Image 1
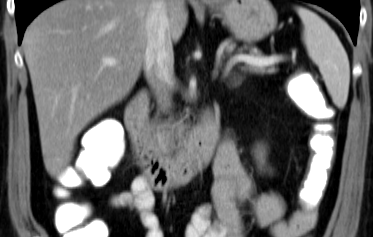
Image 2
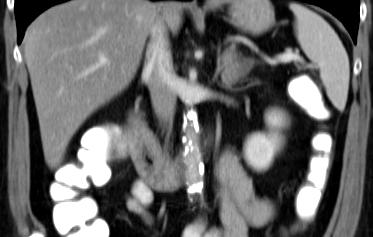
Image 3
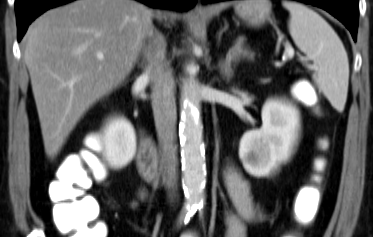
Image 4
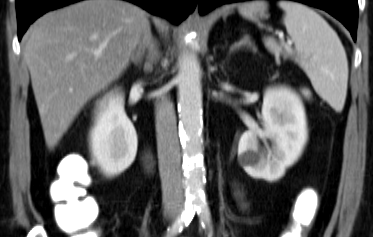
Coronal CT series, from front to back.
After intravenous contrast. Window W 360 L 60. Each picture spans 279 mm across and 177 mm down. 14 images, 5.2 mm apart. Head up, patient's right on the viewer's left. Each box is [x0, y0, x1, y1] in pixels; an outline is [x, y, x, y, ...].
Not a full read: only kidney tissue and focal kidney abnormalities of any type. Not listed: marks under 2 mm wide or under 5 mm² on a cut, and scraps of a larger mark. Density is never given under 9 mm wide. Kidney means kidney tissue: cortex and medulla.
Left kidney: first seen on image 2. The right kidney comes into view on image 2. Image 2: right kidney [112, 132, 132, 158] and left kidney [241, 108, 289, 172]. A focal lesion on the left continues beyond image 4.
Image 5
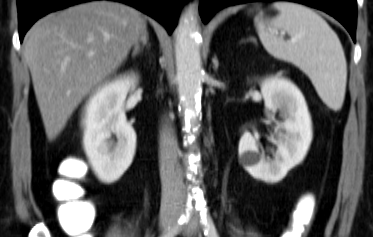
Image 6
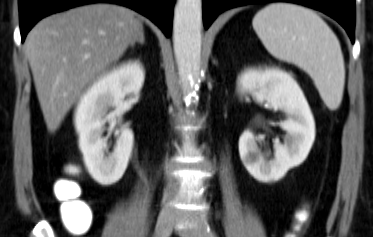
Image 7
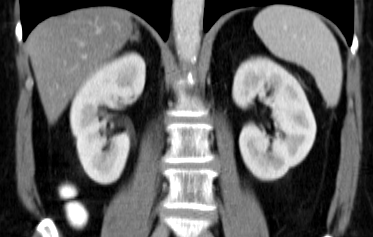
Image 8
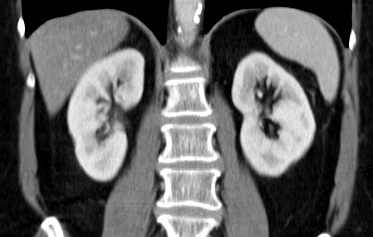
Image 5: right kidney [81, 72, 140, 185] and left kidney outline [273, 77, 285, 77, 290, 79, 303, 94, 310, 114, 313, 134, 312, 143, 303, 161, 296, 166, 281, 181, 274, 184, 268, 184, 266, 182, 255, 180, 245, 168, 247, 166, 257, 164, 261, 157, 251, 150, 245, 151, 239, 155, 239, 142, 242, 135, 245, 132, 250, 132, 256, 140, 258, 149, 265, 158, 270, 161, 273, 159, 277, 147, 281, 141, 281, 140, 277, 136, 275, 136, 275, 129, 278, 126, 278, 124, 282, 121, 282, 118, 278, 111, 273, 112, 273, 119, 267, 115, 265, 102, 260, 94, 262, 81, 267, 78]. The left kidney has a focal lesion of 1.8 x 1.4 cm, medial lower pole, seen from image 3 to 6; on image 4 it is at [237, 148, 262, 167]; mean about 15 HU, close to water in density, lower than the kidney tissue beside it (about 130 HU).
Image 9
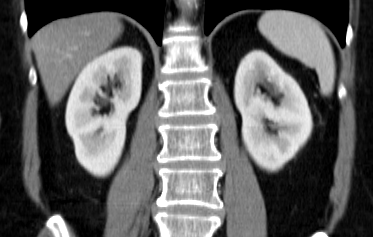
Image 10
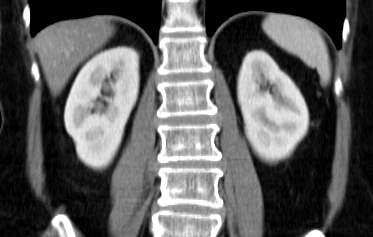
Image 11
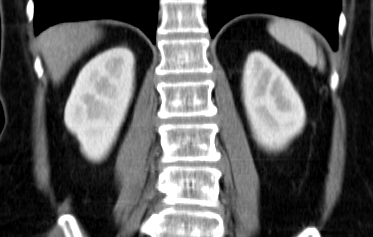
On image 9, right kidney [63, 44, 144, 180] and left kidney [232, 48, 315, 174].
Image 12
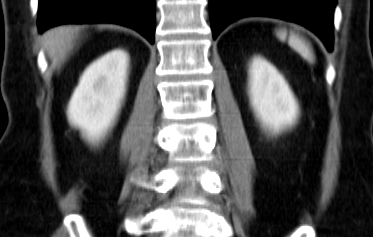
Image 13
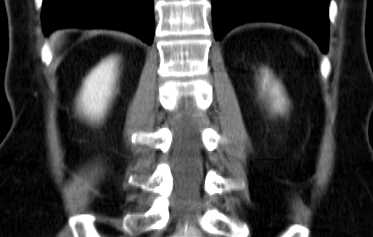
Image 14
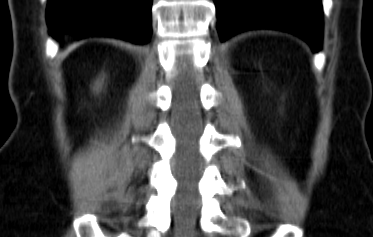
Image 13: right kidney [74, 54, 120, 124] and left kidney [258, 68, 289, 110]. Left kidney: last seen on image 13. Right kidney: last seen on image 13.
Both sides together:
The right kidney measures about 11 cm from pole to pole (tissue volume about 140 mL), with no marked focal lesions.
The left kidney measures about 10.5 cm from pole to pole (tissue volume about 140 mL), with one marked focal lesion seen on these images.